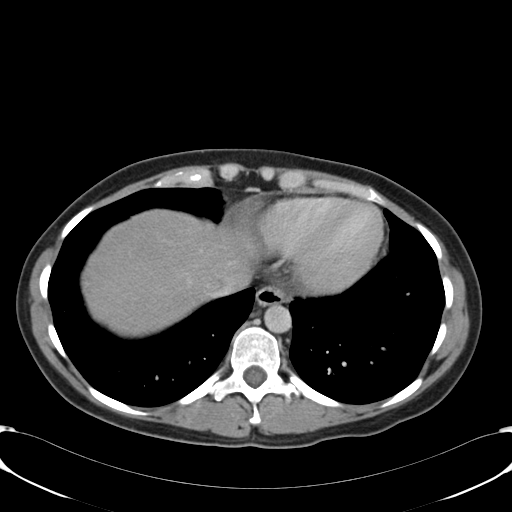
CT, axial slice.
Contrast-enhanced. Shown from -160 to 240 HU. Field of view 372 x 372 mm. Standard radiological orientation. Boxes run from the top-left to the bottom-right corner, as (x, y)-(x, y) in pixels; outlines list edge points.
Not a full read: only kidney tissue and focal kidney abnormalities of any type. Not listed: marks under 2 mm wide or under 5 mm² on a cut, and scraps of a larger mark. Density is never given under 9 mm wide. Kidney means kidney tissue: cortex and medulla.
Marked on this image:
No kidney is on this slice, which lies about 3 cm above the level of the kidneys.